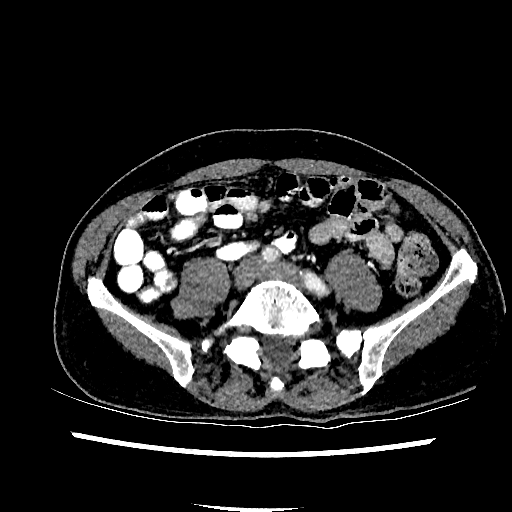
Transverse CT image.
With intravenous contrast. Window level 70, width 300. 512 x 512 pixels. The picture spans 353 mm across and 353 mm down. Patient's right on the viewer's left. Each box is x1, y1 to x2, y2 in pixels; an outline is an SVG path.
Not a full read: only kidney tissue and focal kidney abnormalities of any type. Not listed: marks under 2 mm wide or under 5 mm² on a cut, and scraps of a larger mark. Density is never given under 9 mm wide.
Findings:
The slice lies below the level of the kidneys, by roughly 6 cm; no kidney tissue is cut.